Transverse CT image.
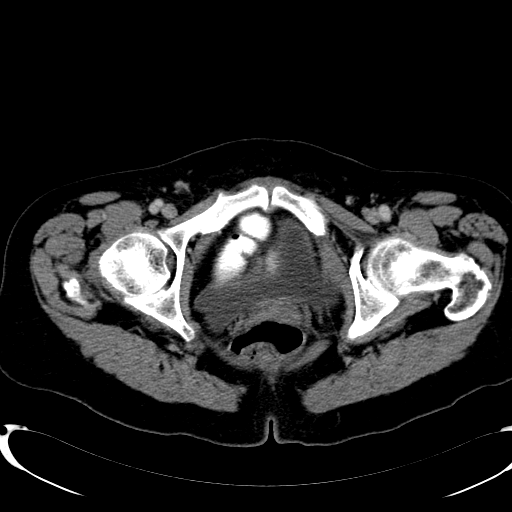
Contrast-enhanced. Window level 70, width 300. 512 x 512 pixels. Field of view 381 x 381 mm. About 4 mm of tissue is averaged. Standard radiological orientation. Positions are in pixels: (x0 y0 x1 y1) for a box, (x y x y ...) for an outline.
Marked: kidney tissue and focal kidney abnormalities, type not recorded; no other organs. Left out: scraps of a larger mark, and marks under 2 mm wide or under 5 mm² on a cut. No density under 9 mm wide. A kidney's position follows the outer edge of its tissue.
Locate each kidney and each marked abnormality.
The slice lies below the level of the kidneys, by roughly 17 cm; no kidney tissue is cut.